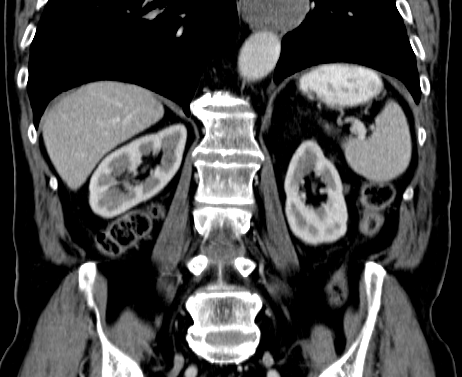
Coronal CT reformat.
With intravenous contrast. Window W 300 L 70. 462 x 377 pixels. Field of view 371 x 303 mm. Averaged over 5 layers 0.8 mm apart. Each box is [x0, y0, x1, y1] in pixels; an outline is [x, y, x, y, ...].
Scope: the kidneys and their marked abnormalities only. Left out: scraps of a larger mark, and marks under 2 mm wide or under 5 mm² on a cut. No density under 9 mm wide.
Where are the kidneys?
The right renal parenchyma is at [87, 122, 189, 219]. Left kidney tissue: [282, 138, 350, 246].
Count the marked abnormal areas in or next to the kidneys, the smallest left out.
None.
No lesion is recorded in either kidney on this cut.